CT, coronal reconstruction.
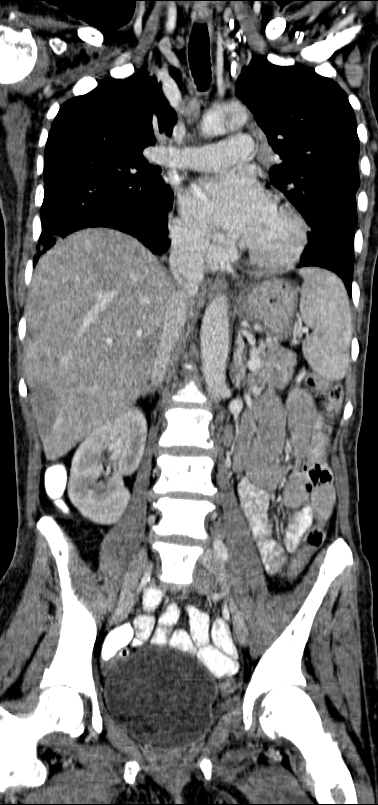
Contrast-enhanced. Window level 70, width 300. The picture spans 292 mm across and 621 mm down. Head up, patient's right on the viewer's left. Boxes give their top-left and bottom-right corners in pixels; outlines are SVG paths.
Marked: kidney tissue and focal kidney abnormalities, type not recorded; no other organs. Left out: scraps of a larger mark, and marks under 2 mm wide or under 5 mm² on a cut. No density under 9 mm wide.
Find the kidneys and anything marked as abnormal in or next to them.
Right kidney tissue: outline M132 412H140L146 420V441L144 443V453L142 455L140 463L132 474L128 476H123L121 478L123 485L128 488L129 492V498L125 509L113 523H96L90 519H87L79 511L69 497L70 476L72 473V470L70 468L72 465L71 463L74 460V456L83 441L92 432Z. The left kidney is not seen on this cut.
No abnormality is recorded in the right kidney on this cut.